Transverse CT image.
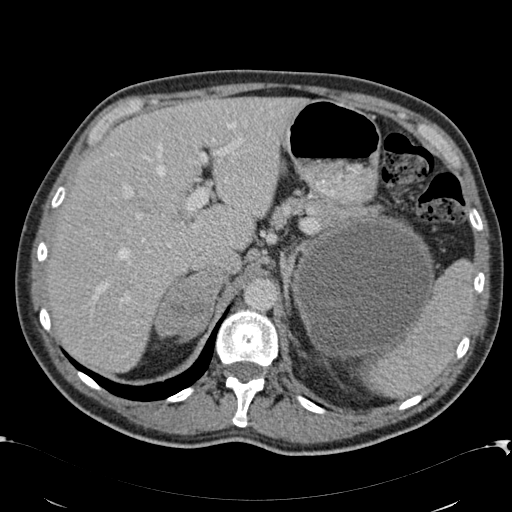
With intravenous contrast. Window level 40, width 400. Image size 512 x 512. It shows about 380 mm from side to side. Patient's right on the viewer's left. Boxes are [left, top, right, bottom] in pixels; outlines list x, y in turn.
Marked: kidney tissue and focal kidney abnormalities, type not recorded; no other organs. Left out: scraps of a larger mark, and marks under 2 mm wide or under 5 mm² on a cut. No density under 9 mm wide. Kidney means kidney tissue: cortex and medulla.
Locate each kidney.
The right kidney is not seen on this cut. Left kidney [346, 343, 389, 357].
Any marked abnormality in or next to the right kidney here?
No.
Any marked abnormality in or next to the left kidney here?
Yes. The left kidney has a focal abnormality of 110 x 98 mm, outline [356, 215, 376, 215, 392, 219, 409, 229, 420, 238, 426, 244, 432, 259, 432, 286, 428, 300, 421, 316, 403, 338, 398, 341, 393, 341, 384, 345, 356, 350, 348, 353, 331, 353, 321, 350, 317, 346, 302, 317, 296, 301, 297, 276, 306, 251, 314, 238, 323, 230, 333, 224]; about 15 HU inside.